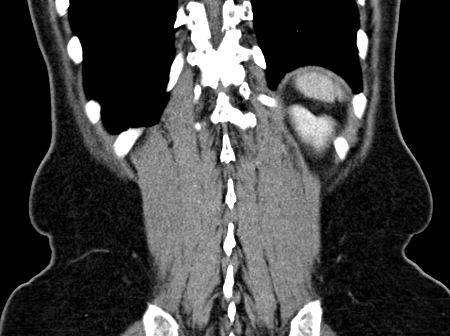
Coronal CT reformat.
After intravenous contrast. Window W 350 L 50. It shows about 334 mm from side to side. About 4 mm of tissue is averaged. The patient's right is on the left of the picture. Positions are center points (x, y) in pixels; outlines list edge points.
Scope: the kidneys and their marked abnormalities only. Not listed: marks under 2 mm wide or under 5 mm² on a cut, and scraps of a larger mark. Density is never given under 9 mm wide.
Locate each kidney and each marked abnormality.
The right kidney is not seen on this cut. Left kidney tissue: outline (291, 107) (299, 107) (305, 109) (312, 116) (316, 118) (332, 120) (334, 126) (334, 132) (332, 137) (325, 144) (321, 146) (312, 145) (299, 134) (291, 114).
No focal abnormality is recorded in the left kidney on this cut.